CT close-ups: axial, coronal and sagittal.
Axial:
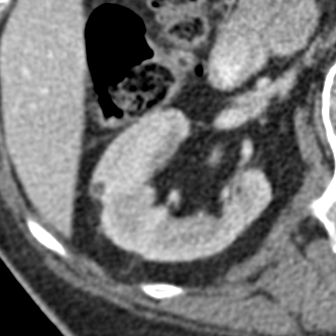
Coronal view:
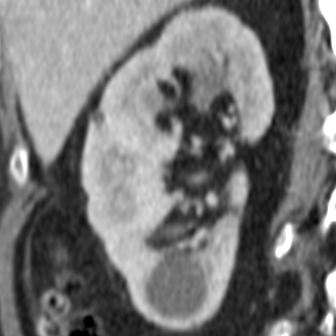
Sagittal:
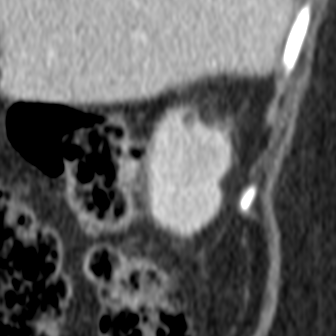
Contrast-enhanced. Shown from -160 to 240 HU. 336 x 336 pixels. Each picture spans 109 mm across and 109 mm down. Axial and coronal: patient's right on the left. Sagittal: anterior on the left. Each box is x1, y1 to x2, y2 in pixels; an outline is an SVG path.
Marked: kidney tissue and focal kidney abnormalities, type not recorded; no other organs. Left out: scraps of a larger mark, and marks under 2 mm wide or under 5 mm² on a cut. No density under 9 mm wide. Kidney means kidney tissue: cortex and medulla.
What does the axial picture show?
Right kidney tissue: x1=90 y1=108 x2=275 y2=266.
6 x 5 mm focal lesion of the right kidney, lateral part, at x1=88 y1=181 x2=108 y2=201.
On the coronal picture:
Right kidney tissue: outline M207 6L224 7L248 25L256 36L264 53L274 89L275 110L264 133L255 139H250L244 135L243 123L239 111L226 84L222 80H193L188 72L177 71L173 74L171 80H165L159 83L160 103L156 125L173 151L163 175L167 213L158 233L151 240L152 244L160 251L162 259L155 270L154 278L147 293L153 305L159 312L170 317H186L192 314L205 289L197 262L189 255L191 245L196 238H202L209 233L223 215L234 214L237 219L235 260L225 292L218 305L212 314L198 326L186 331H165L134 306L135 300L133 296L88 218V198L82 178V163L90 124L96 123L99 126L102 124L104 120L99 108L115 75L127 62L161 37L167 25L174 20L180 12L198 10Z.
- Right renal focal lesion, at x1=89 y1=111 x2=106 y2=128; under 5 mm on this cut.
- The right kidney has a focal lesion of 22 x 18 mm, lower pole, at x1=145 y1=250 x2=207 y2=319.
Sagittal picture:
Right kidney x1=144 y1=105 x2=234 y2=242.
- Focal lesion of the right kidney, at x1=181 y1=111 x2=199 y2=128; under 5 mm on this cut.
Axial x1=88 y1=181 x2=108 y2=201, coronal x1=89 y1=111 x2=106 y2=128 and sagittal x1=181 y1=111 x2=199 y2=128 show the same focal lesion: right kidney, lateral part, at the junction of the interpolar region and upper pole, 5 mm wide, 5 mm deep and 4 mm tall on these cuts.